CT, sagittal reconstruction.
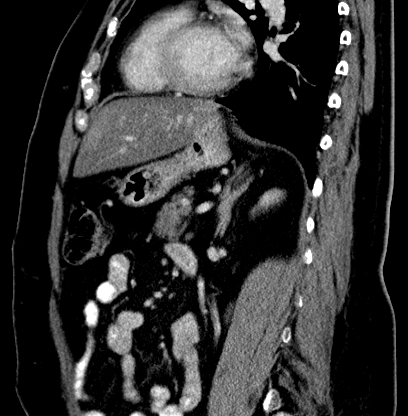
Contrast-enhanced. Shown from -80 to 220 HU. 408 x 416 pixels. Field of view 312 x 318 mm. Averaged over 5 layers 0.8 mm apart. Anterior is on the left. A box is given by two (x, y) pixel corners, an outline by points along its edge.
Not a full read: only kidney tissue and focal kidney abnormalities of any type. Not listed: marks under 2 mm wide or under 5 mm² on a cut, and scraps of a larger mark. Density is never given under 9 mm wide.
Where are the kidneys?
Left kidney tissue: (257, 188)-(284, 210).
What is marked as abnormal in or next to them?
No focal lesion is recorded in the left kidney on this cut.